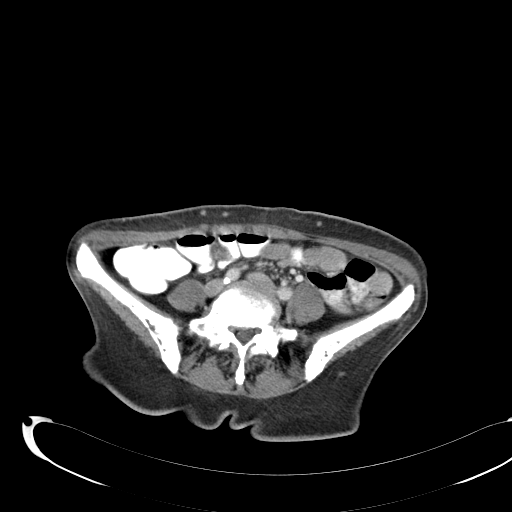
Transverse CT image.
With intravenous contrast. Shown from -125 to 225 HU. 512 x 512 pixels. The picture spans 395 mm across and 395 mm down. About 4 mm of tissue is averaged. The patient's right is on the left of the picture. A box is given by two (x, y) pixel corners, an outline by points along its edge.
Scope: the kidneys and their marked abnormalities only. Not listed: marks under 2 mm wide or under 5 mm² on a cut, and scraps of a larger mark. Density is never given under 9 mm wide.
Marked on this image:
The slice lies below the level of the kidneys, by less than 3 cm; no kidney tissue is cut.